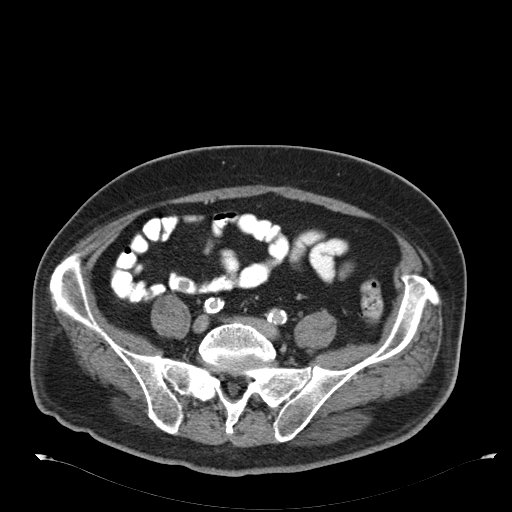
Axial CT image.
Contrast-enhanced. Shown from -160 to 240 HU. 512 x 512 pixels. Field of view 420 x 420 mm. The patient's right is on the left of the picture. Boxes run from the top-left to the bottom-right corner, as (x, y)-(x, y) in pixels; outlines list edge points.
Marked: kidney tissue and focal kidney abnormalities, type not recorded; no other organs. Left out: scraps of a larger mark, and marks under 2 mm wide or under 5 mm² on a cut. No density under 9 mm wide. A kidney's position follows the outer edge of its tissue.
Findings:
The slice lies below the level of the kidneys, by about 9 cm; no kidney tissue is cut.